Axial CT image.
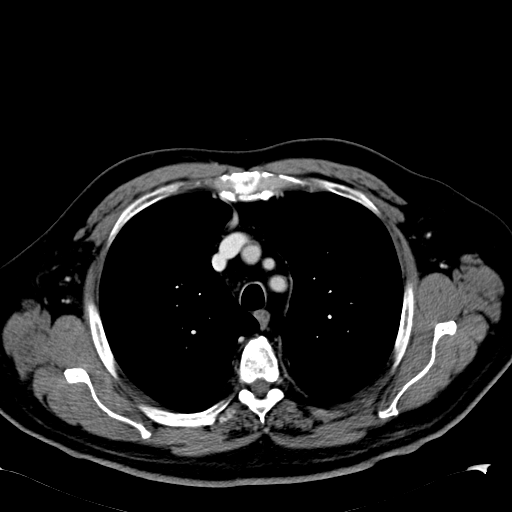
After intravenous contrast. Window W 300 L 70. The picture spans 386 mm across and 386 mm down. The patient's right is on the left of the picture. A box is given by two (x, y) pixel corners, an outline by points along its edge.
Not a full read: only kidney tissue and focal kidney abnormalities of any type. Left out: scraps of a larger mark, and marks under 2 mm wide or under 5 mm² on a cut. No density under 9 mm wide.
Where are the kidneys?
No kidney is on this slice, which lies roughly 24 cm above the level of the kidney.
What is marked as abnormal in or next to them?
None.